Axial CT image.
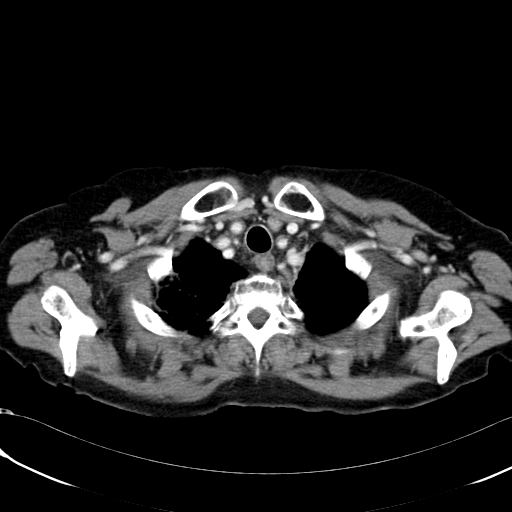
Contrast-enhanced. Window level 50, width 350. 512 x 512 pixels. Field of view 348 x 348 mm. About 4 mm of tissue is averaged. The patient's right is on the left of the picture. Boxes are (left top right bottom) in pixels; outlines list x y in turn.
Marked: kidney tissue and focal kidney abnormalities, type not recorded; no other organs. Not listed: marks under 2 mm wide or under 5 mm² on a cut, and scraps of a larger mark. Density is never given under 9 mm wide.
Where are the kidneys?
The slice lies above the level of the kidneys, by roughly 25 cm; no kidney tissue is cut.
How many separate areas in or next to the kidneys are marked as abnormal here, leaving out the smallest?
None.